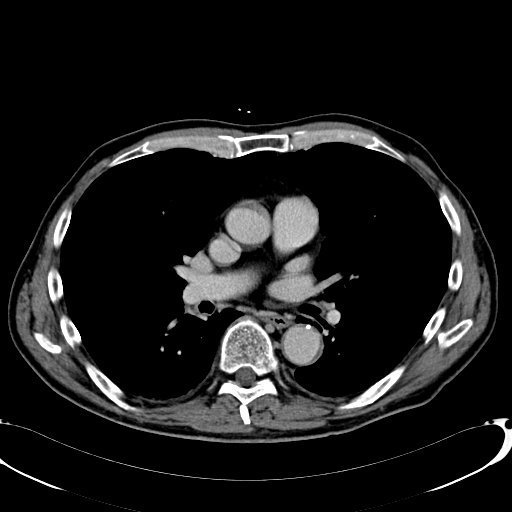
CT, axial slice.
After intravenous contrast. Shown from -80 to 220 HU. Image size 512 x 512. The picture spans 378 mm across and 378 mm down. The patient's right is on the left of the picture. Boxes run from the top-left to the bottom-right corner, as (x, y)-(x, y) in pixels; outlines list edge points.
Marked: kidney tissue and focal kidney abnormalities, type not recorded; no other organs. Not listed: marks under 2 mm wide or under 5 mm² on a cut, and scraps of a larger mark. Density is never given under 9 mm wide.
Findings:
This slice is roughly 15 cm above the level of the kidneys and shows no kidney.